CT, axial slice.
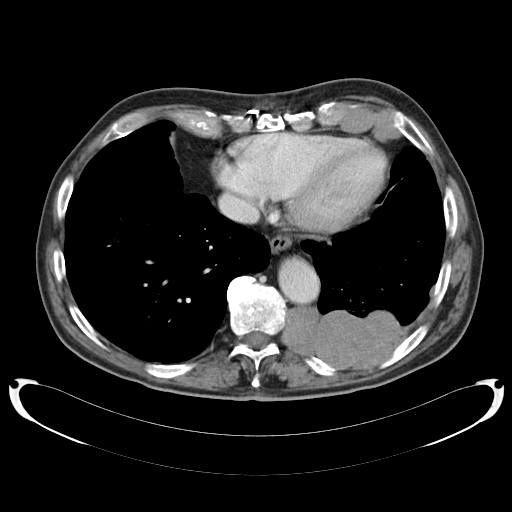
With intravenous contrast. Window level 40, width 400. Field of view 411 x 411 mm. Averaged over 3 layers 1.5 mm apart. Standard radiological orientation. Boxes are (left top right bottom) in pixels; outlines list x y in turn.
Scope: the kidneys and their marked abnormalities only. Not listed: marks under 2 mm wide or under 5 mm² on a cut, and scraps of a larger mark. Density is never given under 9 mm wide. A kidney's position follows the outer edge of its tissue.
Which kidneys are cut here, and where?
No kidney is on this slice, which lies about 7 cm above the level of the kidneys.
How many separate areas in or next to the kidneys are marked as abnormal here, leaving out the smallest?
None.